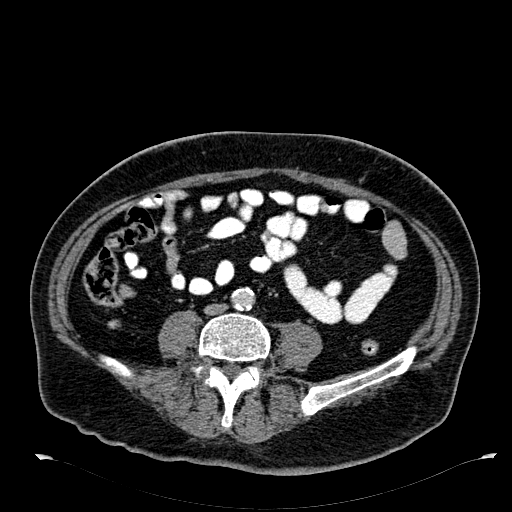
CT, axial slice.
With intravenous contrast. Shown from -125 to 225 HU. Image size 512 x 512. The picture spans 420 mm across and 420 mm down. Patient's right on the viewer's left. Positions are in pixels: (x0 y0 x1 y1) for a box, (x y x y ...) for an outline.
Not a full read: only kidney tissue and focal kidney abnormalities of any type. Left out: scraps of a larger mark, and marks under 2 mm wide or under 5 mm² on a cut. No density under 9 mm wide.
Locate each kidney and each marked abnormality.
This slice is roughly 5 cm below the level of the kidneys and shows no kidney.